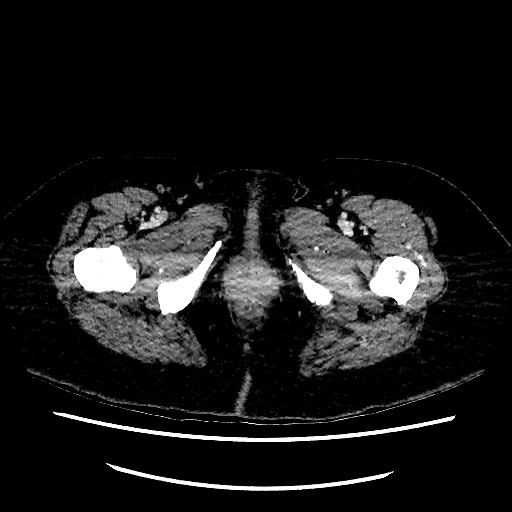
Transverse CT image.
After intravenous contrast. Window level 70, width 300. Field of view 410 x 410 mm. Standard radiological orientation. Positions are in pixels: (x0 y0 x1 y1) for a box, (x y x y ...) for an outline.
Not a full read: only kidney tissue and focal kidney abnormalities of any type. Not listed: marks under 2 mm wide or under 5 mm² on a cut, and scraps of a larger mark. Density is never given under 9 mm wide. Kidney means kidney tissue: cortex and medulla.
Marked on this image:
The slice lies below the level of the kidneys, by roughly 19 cm; no kidney tissue is cut.